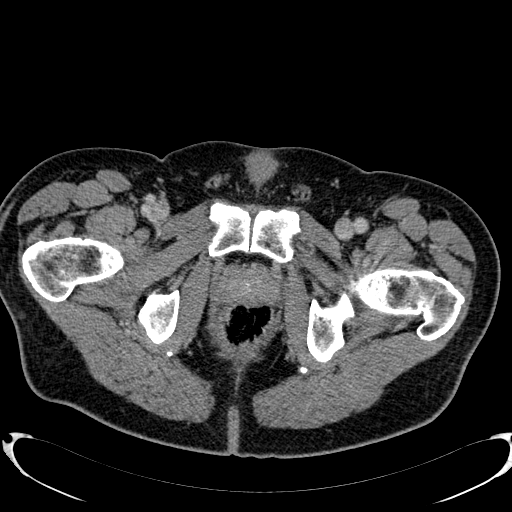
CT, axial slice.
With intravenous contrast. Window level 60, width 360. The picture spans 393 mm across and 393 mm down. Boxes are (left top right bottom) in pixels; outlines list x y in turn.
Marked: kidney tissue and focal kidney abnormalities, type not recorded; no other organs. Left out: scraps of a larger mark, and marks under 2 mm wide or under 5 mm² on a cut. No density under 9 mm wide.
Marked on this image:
No kidney is on this slice, which lies about 20 cm below the level of the kidneys.